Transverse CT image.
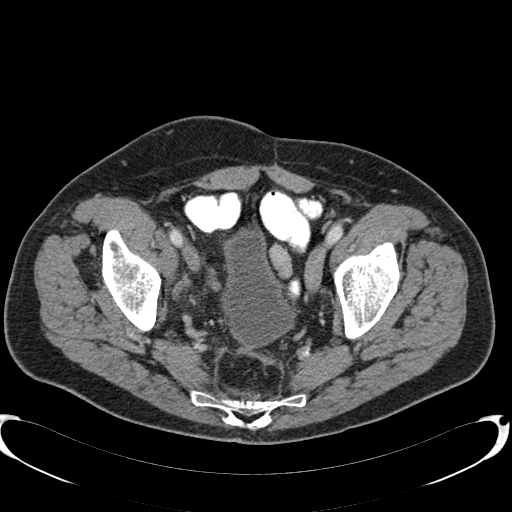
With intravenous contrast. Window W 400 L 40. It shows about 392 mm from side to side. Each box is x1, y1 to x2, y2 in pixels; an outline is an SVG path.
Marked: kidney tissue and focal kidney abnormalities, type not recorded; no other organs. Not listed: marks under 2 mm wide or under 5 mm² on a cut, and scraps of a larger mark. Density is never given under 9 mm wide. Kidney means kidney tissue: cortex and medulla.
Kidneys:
The slice lies below the level of the kidneys, by roughly 11 cm; no kidney tissue is cut.